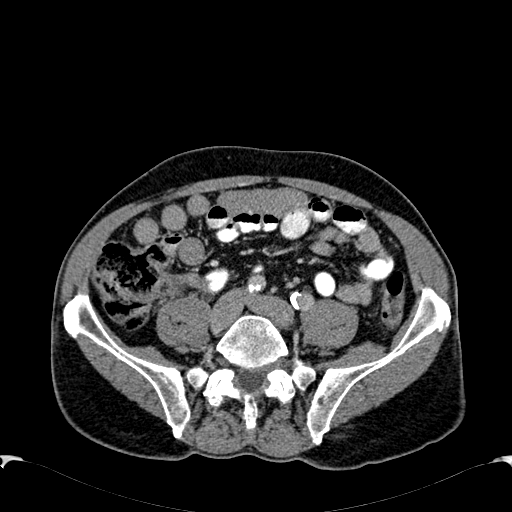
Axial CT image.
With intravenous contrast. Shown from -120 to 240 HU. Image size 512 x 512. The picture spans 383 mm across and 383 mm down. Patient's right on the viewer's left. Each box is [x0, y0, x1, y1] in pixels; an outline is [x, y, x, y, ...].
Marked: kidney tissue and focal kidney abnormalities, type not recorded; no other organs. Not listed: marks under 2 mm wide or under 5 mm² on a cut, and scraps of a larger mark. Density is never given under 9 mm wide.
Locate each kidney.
The slice lies below the level of the kidneys, by roughly 5 cm; no kidney tissue is cut.
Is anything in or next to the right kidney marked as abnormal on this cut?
No.
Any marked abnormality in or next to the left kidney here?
No.